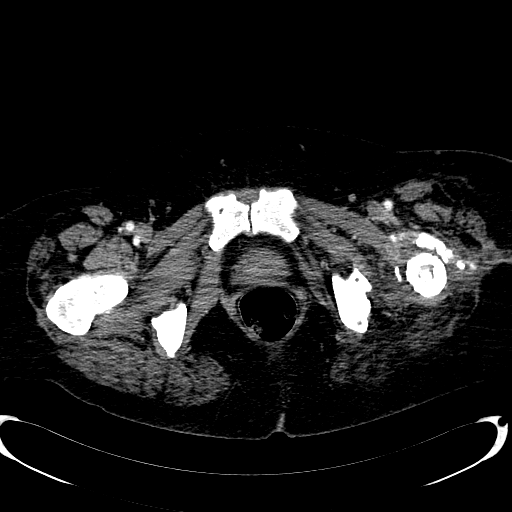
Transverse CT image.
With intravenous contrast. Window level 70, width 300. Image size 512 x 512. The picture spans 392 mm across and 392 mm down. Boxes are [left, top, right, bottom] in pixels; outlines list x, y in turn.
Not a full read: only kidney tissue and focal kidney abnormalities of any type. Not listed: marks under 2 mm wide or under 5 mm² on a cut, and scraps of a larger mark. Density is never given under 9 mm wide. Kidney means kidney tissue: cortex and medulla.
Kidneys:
No kidney is on this slice, which lies about 22 cm below the level of the kidneys.